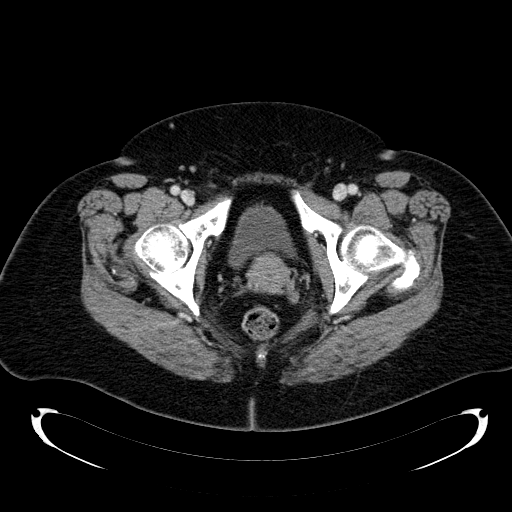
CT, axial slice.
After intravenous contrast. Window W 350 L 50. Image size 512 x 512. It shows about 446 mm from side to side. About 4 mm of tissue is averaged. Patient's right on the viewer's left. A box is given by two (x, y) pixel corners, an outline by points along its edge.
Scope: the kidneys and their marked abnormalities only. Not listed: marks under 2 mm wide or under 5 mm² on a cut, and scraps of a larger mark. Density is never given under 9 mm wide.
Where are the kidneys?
The slice lies below the level of the kidneys, by about 16 cm; no kidney tissue is cut.
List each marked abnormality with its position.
None.